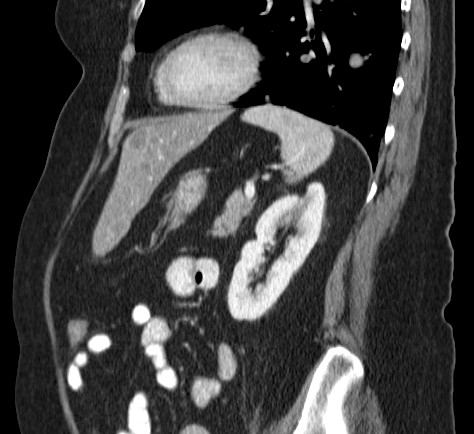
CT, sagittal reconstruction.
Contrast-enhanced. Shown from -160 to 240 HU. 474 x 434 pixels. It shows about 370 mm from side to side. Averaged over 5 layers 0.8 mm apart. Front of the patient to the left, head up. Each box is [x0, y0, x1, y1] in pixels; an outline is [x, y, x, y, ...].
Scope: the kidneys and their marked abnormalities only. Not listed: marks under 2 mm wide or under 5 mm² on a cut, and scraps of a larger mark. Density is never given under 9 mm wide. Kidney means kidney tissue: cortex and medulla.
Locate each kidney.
Left kidney tissue: [226, 181, 327, 323].
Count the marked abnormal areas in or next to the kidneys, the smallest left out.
None.
No focal abnormality is recorded in the left kidney on this cut.